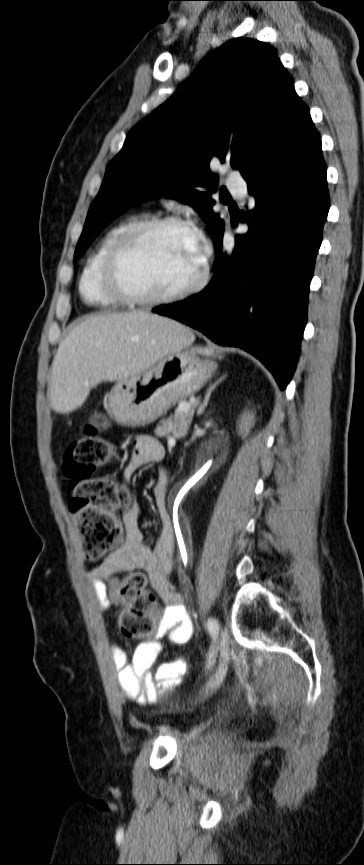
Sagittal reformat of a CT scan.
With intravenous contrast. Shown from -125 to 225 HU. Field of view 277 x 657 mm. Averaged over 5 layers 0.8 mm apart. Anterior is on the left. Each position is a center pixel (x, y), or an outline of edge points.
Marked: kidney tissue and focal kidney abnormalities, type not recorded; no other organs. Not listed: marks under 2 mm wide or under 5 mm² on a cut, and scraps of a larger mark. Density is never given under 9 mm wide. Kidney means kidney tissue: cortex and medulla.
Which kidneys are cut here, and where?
Left kidney tissue: outline (243, 413) (251, 413) (255, 420) (251, 431) (247, 435) (242, 435) (239, 432) (239, 419) (243, 415).
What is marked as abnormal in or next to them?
The left kidney shows no marked focal abnormality here.